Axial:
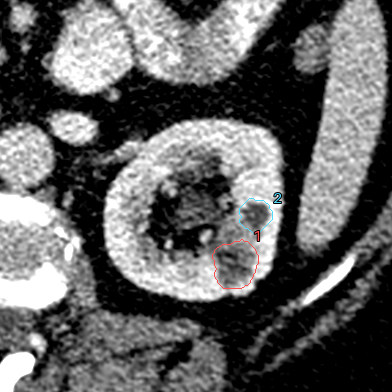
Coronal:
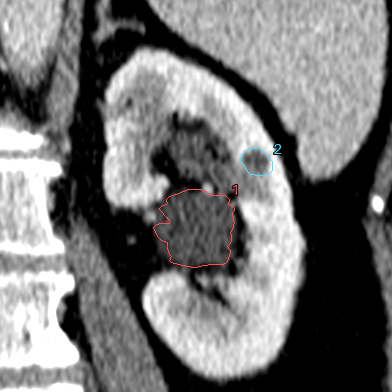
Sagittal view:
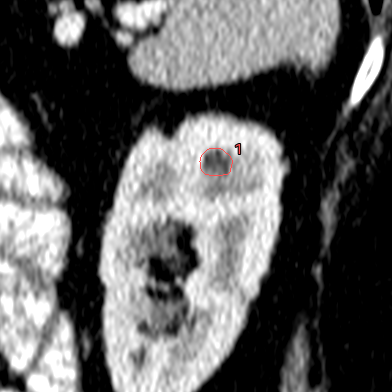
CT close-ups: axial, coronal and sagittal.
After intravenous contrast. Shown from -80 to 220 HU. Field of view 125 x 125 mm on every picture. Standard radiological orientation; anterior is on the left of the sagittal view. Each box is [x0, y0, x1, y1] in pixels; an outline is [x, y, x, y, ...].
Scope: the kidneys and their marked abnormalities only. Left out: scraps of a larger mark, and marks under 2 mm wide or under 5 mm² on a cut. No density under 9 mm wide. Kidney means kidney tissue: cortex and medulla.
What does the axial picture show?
Left kidney tissue: [100, 113, 289, 305].
1. The left kidney has a lesion of 16 by 14 mm, posterolateral part, average density 25 HU, hypodense to the adjacent parenchyma (150 HU).
2. 10 by 10 mm lesion of the left kidney, lateral part, attenuation near 15 HU, near water density.
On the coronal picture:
Left kidney tissue: outline [146, 48, 170, 51, 183, 60, 193, 61, 234, 89, 236, 94, 243, 99, 265, 127, 267, 134, 271, 138, 271, 143, 279, 156, 279, 160, 285, 168, 293, 195, 293, 212, 300, 236, 305, 243, 306, 256, 302, 261, 301, 282, 293, 303, 293, 314, 286, 340, 274, 360, 263, 370, 244, 376, 237, 376, 229, 380, 215, 380, 197, 373, 182, 361, 176, 353, 170, 350, 156, 327, 150, 323, 144, 311, 142, 304, 143, 291, 149, 279, 161, 273, 181, 273, 185, 277, 187, 284, 195, 292, 207, 297, 216, 304, 223, 304, 227, 299, 227, 293, 232, 280, 240, 274, 243, 266, 246, 257, 247, 235, 247, 226, 242, 210, 241, 197, 229, 178, 230, 158, 222, 146, 214, 145, 209, 141, 201, 142, 200, 138, 204, 134, 204, 129, 200, 120, 196, 117, 172, 116, 167, 120, 166, 140, 151, 157, 151, 174, 156, 185, 155, 201, 143, 210, 124, 210, 116, 206, 108, 198, 104, 188, 104, 159, 107, 151, 105, 124, 107, 115, 107, 90, 111, 81, 132, 54].
1. Area marked in the left renal sinus, lesion or part of the collecting system, not told apart.
2. 10 by 8 mm lesion of the left kidney, lateral part.
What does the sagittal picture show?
The left renal parenchyma is at [95, 113, 288, 391].
1. 10 by 9 mm lesion of the left kidney.
Axial [239, 198, 273, 234], coronal [240, 148, 273, 176] and sagittal [199, 148, 233, 176] show the same lesion: left kidney, lateral part, at the junction of the mid portion and upper pole, 10 mm wide, 10 mm deep and 8 mm tall on these cuts.